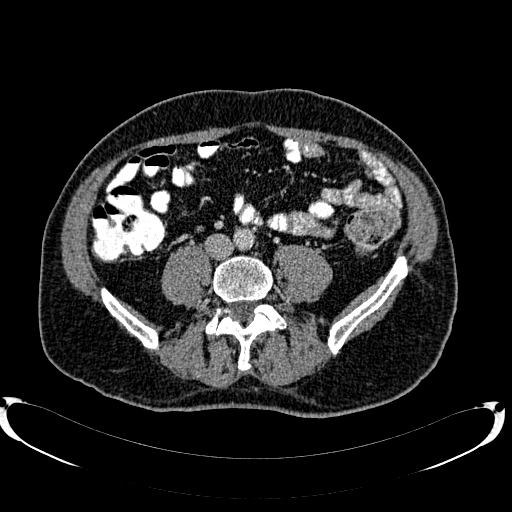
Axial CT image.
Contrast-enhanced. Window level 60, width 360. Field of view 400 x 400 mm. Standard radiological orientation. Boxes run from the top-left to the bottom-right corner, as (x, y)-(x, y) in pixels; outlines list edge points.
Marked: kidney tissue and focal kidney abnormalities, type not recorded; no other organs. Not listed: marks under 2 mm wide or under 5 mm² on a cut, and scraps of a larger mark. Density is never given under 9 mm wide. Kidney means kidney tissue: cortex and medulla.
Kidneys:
This slice is about 3 cm below the level of the kidneys and shows no kidney.